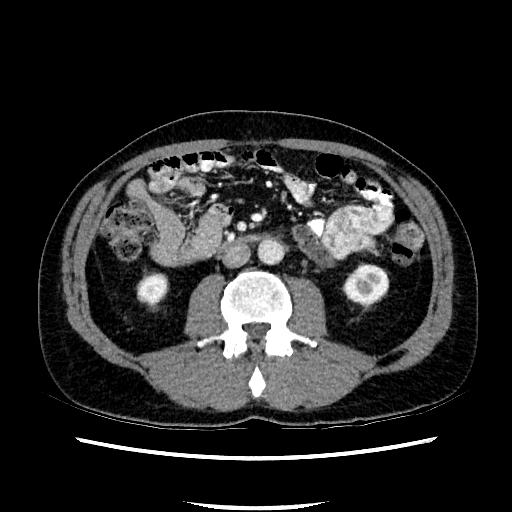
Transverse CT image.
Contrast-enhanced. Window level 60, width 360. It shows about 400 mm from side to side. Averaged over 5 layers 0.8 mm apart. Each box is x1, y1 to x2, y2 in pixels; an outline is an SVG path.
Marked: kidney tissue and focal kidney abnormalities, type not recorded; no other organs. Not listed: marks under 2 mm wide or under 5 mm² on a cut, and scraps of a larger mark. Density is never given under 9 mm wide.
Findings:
The right renal parenchyma is at x1=136 y1=271 x2=171 y2=308, at the level of its lower third. Left kidney x1=341 y1=262 x2=390 y2=308, cut through its lower third.
No focal abnormality is marked in either kidney on this image.